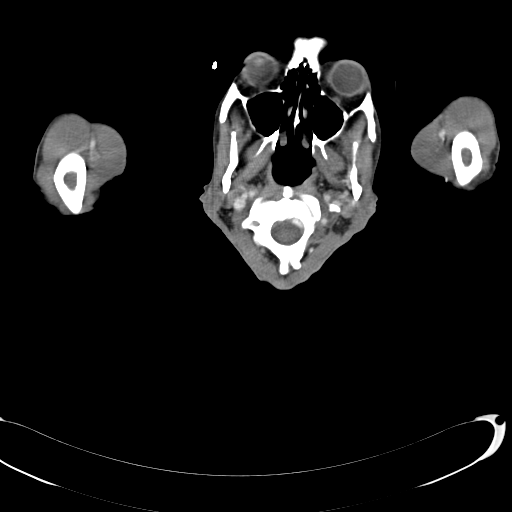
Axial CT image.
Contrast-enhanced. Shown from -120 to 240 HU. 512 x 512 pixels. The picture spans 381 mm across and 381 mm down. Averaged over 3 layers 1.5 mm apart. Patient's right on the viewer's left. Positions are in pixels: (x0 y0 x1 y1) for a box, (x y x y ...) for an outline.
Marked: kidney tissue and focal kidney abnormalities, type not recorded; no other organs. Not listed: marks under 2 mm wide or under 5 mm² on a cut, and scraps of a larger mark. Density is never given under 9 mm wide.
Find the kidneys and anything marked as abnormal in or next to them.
No kidney is on this slice, which lies roughly 43 cm above the level of the kidney.